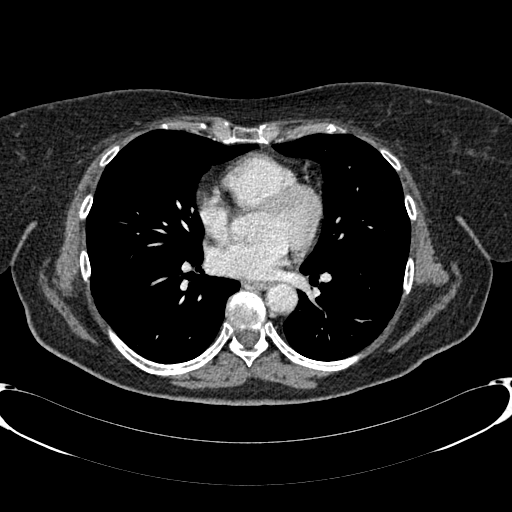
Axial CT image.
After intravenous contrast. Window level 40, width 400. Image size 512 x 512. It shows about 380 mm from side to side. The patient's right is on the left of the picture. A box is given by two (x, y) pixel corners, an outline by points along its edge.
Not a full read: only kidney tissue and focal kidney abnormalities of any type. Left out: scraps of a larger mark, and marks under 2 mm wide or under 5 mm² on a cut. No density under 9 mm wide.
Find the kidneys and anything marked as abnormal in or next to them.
This slice is about 12 cm above the level of the kidney and shows no kidney.